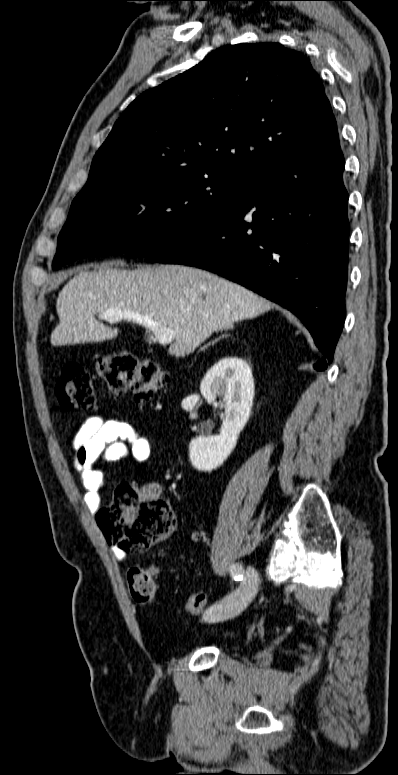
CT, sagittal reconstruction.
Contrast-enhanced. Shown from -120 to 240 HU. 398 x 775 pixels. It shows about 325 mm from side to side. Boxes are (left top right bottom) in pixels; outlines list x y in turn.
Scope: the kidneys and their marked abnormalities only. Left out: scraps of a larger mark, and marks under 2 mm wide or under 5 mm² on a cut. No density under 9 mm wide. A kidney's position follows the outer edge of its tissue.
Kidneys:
Right kidney tissue: (188 353 256 474).
No focal abnormality is marked in the right kidney on this image.